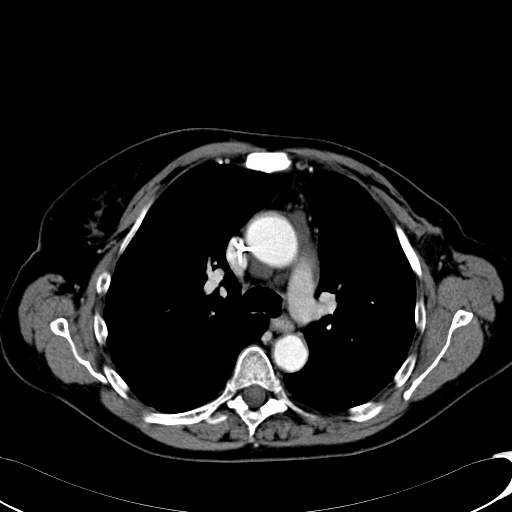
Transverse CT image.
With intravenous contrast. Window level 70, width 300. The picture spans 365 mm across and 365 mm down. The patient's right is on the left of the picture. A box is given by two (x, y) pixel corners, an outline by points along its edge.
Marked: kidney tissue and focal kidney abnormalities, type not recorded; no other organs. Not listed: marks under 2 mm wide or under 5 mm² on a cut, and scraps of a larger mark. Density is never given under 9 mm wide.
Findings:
The slice lies above the level of the kidneys, by roughly 14 cm; no kidney tissue is cut.